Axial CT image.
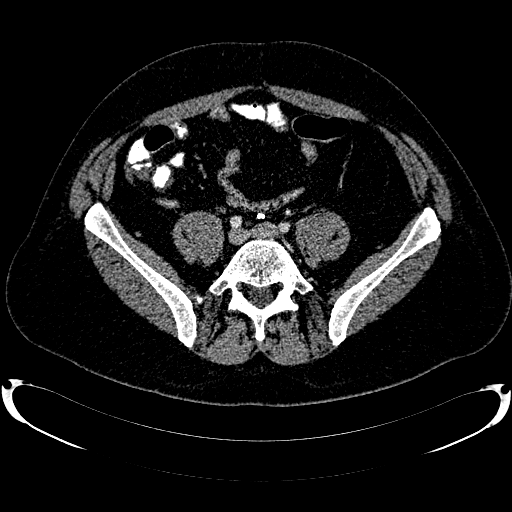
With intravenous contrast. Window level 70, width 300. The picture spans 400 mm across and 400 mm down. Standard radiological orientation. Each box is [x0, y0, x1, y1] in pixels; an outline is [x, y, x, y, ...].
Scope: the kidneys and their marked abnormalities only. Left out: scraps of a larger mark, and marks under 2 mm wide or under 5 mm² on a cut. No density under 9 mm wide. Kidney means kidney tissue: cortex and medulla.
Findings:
No kidney is on this slice, which lies roughly 7 cm below the level of the kidneys.